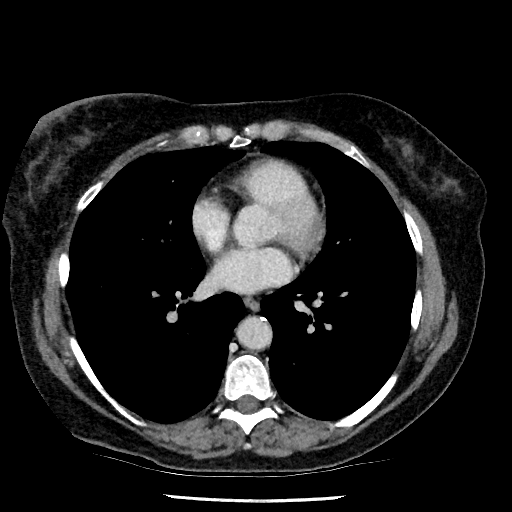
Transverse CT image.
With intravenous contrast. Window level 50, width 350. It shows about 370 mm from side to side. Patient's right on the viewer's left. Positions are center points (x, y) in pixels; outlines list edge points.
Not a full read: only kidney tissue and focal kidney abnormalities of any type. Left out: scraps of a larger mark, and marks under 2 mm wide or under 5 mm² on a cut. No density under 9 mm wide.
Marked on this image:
This slice is about 11 cm above the level of the kidneys and shows no kidney.